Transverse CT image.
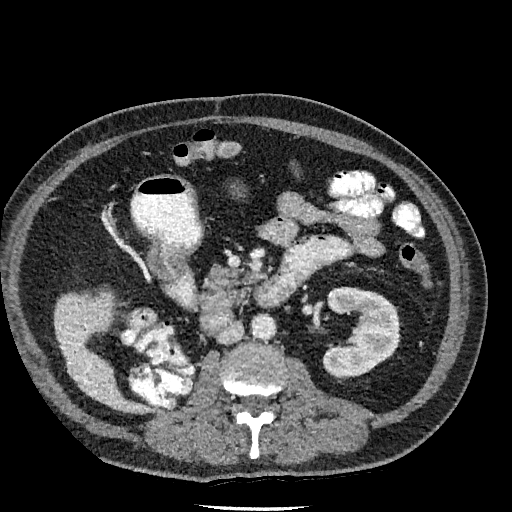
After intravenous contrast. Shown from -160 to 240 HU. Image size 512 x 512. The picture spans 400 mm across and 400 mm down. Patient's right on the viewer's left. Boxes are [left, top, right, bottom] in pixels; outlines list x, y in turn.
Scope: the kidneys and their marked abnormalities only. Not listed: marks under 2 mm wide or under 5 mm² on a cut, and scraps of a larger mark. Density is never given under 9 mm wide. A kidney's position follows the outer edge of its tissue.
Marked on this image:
The right renal fossa holds no kidney. Left kidney tissue: outline [341, 287, 350, 287, 356, 290, 361, 290, 363, 292, 372, 293, 387, 301, 394, 308, 398, 318, 399, 341, 394, 352, 388, 358, 381, 361, 370, 369, 360, 374, 339, 377, 333, 375, 326, 369, 324, 364, 325, 355, 331, 349, 342, 349, 350, 347, 353, 344, 357, 331, 361, 325, 361, 317, 356, 311, 332, 312, 327, 307, 327, 294, 331, 290], cut through its mid portion.
No lesion is recorded in the left kidney on this cut.